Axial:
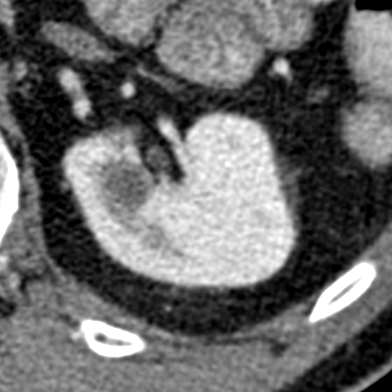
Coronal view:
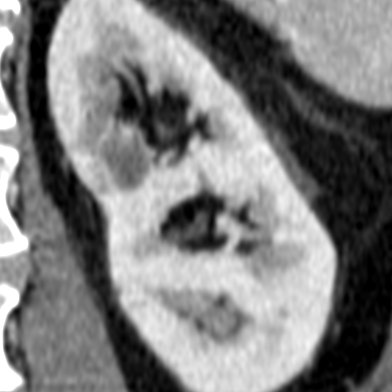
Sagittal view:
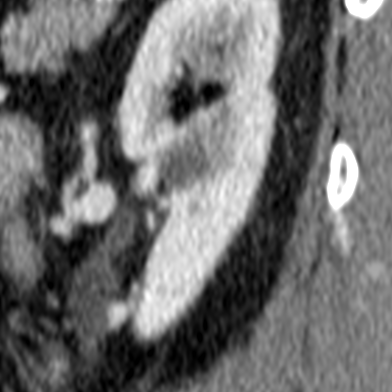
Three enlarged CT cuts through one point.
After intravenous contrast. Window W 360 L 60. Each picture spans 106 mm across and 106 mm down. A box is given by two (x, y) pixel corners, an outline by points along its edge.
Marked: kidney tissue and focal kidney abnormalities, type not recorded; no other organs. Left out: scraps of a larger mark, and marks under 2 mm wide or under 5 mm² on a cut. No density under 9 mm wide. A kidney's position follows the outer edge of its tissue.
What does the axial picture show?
Left kidney tissue: outline (212, 114) (244, 117) (253, 120) (255, 125) (264, 128) (265, 135) (270, 143) (270, 156) (276, 161) (281, 194) (287, 199) (293, 221) (293, 230) (298, 232) (298, 236) (293, 239) (290, 260) (279, 269) (275, 276) (261, 279) (258, 284) (247, 287) (184, 287) (179, 284) (167, 284) (165, 279) (154, 279) (151, 276) (134, 273) (126, 265) (120, 265) (116, 258) (111, 256) (105, 247) (94, 239) (94, 234) (89, 231) (83, 217) (83, 211) (75, 203) (69, 178) (63, 174) (63, 154) (68, 152) (73, 142) (78, 142) (87, 136) (95, 136) (97, 131) (130, 128) (133, 132) (133, 145) (138, 148) (140, 160) (135, 162) (132, 159) (104, 159) (100, 171) (100, 180) (103, 191) (110, 195) (111, 202) (115, 206) (134, 209) (144, 202) (148, 192) (159, 192) (162, 187) (174, 187) (186, 182) (183, 154) (186, 149) (189, 129) (194, 127) (201, 117) (208, 117); the slice crosses its interpolar region.
The left kidney has a focal lesion of 16 by 12 mm, medial part, at (98, 157)-(149, 211); mean about 30 HU, darker than the nearby kidney tissue (about 155 HU).
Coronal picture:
Left kidney tissue: outline (69, 0) (140, 0) (169, 24) (180, 30) (188, 39) (194, 41) (207, 54) (215, 69) (227, 83) (234, 87) (253, 112) (265, 130) (279, 160) (287, 169) (304, 199) (313, 209) (315, 216) (325, 230) (326, 236) (331, 241) (337, 253) (337, 272) (334, 282) (334, 298) (329, 308) (323, 336) (308, 365) (276, 391) (189, 391) (148, 347) (122, 308) (109, 272) (108, 229) (105, 211) (75, 172) (63, 150) (51, 110) (48, 88) (49, 54) (52, 48) (52, 37) (57, 32) (62, 10).
The left kidney has a focal lesion of 16 by 11 mm, medial interpolar region, at (98, 137)-(151, 192).
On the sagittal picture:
Left kidney tissue: outline (168, 0) (277, 0) (279, 49) (273, 76) (274, 125) (273, 138) (268, 146) (262, 177) (258, 182) (252, 204) (214, 273) (200, 288) (193, 304) (185, 309) (180, 318) (169, 329) (158, 335) (144, 336) (140, 335) (135, 328) (135, 309) (139, 303) (139, 291) (147, 273) (153, 243) (159, 236) (170, 212) (170, 192) (186, 188) (188, 186) (188, 175) (201, 172) (208, 164) (209, 160) (203, 136) (197, 129) (193, 129) (188, 138) (184, 140) (172, 141) (155, 167) (145, 162) (129, 161) (120, 149) (120, 97) (125, 92) (131, 64) (136, 59) (139, 42) (147, 32) (153, 16).
18 by 12 mm focal lesion of the left kidney, interpolar region, at (155, 127)-(211, 192).
The focal lesion at (98, 157)-(149, 211) (axial), (98, 137)-(151, 192) (coronal) and (155, 127)-(211, 192) (sagittal) is one and the same: left kidney, medial interpolar region, transverse 13 mm, AP 14 mm, craniocaudal 16 mm.